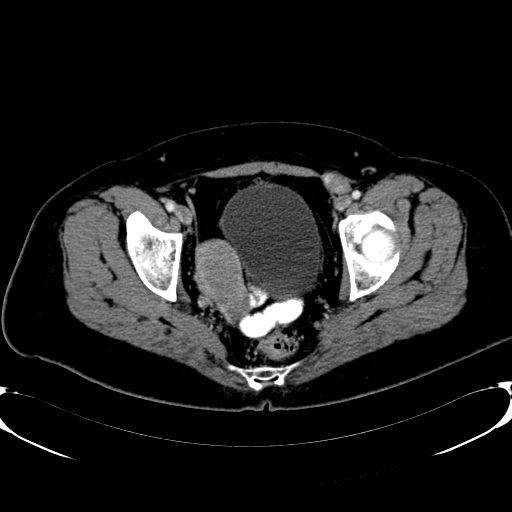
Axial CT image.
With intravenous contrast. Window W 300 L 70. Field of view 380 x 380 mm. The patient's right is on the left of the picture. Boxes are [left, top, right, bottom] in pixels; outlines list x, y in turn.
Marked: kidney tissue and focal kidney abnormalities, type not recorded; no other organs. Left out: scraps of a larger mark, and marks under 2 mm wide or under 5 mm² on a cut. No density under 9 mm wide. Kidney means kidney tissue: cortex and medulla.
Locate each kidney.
No kidney is on this slice, which lies about 13 cm below the level of the kidney.
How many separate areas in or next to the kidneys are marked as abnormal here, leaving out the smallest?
None.